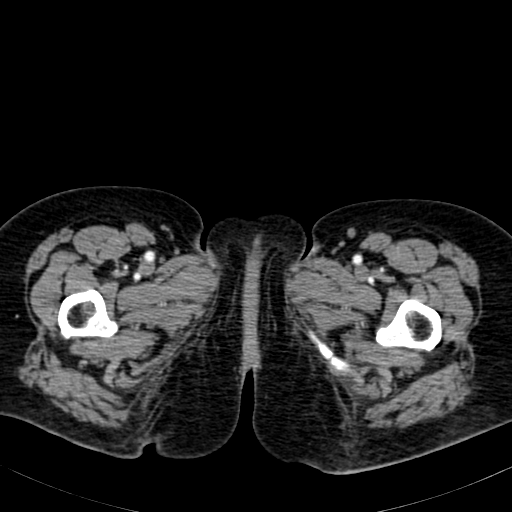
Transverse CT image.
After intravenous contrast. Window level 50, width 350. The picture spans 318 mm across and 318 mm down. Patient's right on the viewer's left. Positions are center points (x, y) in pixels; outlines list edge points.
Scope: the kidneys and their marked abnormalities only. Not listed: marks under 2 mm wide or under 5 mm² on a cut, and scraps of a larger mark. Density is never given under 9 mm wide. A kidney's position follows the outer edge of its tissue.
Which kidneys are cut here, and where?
No kidney is on this slice, which lies roughly 25 cm below the level of the kidneys.
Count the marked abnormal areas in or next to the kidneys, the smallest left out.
None.